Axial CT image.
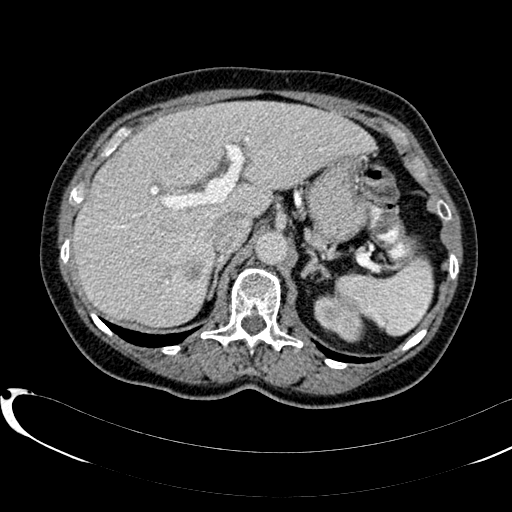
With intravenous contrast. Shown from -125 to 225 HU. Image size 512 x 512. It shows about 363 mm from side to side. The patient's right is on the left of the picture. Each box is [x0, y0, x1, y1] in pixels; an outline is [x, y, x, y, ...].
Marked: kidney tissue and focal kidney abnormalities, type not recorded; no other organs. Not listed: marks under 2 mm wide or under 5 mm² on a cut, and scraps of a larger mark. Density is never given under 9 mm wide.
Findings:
The right kidney is not seen on this cut. The left renal parenchyma is at [313, 294, 366, 343], at the level of its upper pole.
No focal abnormality is marked in the left kidney on this image.